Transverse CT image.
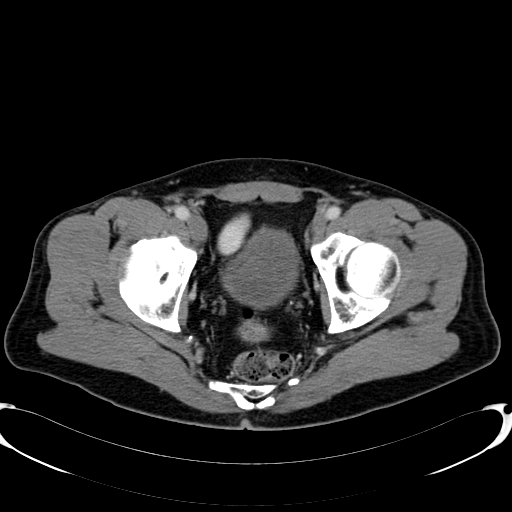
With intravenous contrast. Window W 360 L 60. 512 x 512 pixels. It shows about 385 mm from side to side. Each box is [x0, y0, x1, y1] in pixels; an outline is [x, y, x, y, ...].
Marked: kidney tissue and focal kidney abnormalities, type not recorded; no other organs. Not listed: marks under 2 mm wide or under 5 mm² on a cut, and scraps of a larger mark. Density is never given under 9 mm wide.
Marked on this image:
No kidney is on this slice, which lies about 14 cm below the level of the kidneys.